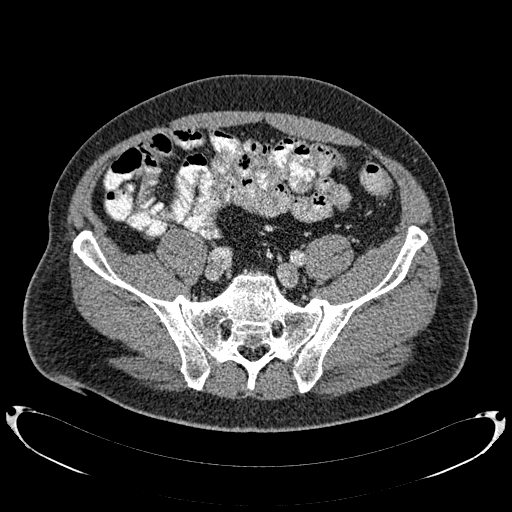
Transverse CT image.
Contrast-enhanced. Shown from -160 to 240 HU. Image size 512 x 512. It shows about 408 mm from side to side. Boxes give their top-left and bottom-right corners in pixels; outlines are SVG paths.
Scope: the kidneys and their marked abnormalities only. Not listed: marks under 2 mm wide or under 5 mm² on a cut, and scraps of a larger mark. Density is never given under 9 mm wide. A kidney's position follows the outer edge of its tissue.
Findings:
No kidney is on this slice, which lies about 5 cm below the level of the kidneys.